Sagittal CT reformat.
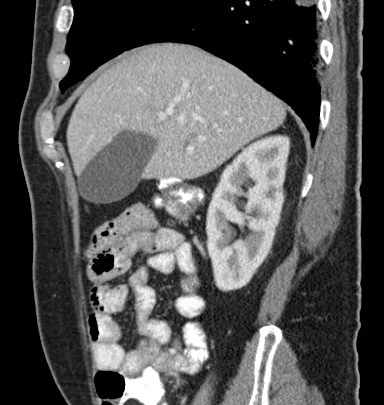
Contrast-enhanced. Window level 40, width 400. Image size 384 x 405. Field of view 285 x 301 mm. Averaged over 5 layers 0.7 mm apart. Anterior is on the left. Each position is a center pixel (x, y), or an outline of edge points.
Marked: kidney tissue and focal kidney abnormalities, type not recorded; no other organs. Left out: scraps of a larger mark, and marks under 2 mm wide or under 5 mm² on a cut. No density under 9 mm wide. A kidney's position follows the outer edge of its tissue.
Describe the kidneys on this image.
Right kidney tissue: outline (277, 136) (286, 137) (289, 142) (289, 148) (285, 164) (284, 180) (282, 182) (282, 192) (284, 195) (284, 200) (282, 202) (280, 216) (273, 235) (270, 249) (263, 261) (244, 285) (237, 289) (221, 290) (217, 285) (214, 262) (209, 251) (209, 238) (207, 233) (208, 212) (214, 194) (221, 182) (223, 173) (228, 167) (232, 165) (238, 155) (241, 154) (246, 148) (252, 144) (262, 139).
No lesion is recorded in the right kidney on this cut.